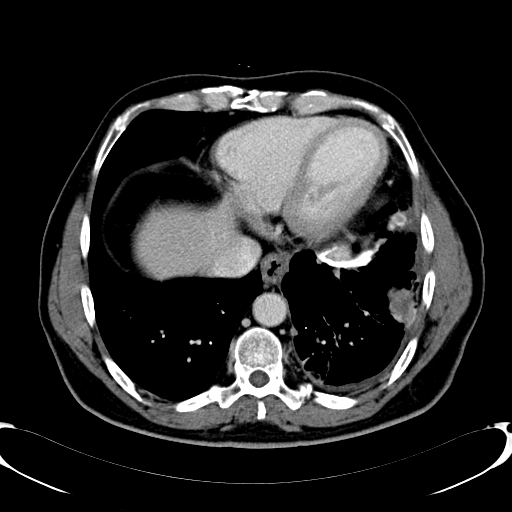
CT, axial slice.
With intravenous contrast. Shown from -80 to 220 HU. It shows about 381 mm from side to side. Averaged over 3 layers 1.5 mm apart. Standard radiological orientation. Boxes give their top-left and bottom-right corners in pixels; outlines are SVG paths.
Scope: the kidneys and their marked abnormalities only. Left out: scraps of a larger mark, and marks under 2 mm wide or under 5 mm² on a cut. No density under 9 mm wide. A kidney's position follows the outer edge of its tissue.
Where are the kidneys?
No kidney is on this slice, which lies about 9 cm above the level of the kidneys.
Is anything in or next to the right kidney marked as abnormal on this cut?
No.
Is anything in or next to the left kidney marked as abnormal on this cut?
No.